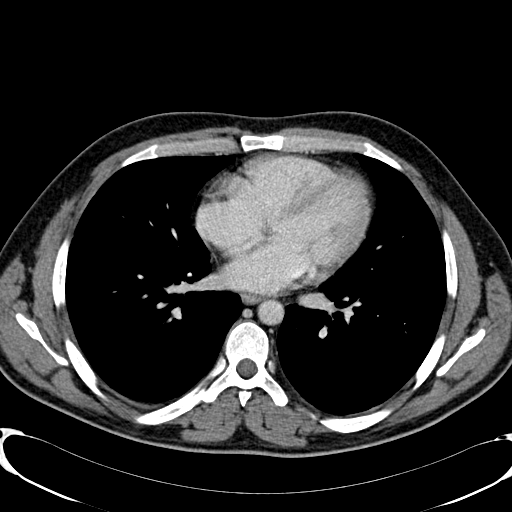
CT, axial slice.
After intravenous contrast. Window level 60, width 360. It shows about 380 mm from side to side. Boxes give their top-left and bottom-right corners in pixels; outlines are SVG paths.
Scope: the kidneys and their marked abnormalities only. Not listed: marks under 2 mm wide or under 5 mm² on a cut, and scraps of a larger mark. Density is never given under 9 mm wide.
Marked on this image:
No kidney is on this slice, which lies about 10 cm above the level of the kidneys.